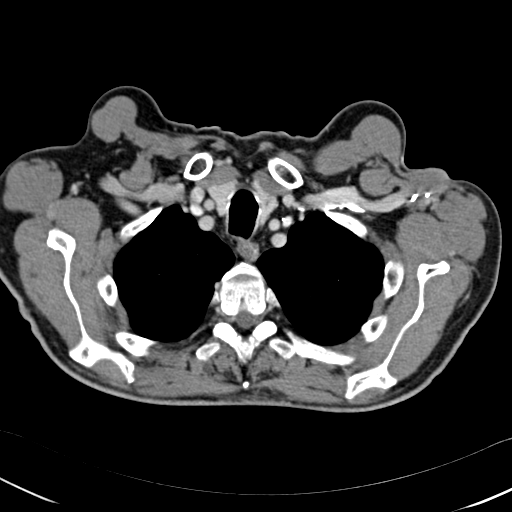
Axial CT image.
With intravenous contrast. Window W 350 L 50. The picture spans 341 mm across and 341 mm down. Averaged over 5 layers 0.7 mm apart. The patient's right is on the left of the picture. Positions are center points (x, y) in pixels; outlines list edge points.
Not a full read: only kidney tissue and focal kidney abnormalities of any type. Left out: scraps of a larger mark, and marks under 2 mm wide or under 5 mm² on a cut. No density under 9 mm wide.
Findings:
The slice lies above the level of the kidneys, by roughly 22 cm; no kidney tissue is cut.